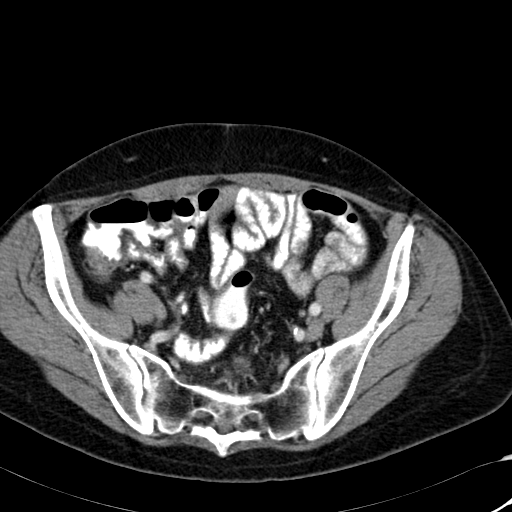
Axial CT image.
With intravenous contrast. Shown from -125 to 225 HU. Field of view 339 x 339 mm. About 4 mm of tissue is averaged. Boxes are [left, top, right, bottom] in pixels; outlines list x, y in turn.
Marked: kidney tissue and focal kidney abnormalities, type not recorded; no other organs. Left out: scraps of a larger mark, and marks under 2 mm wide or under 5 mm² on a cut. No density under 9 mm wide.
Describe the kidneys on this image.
No kidney is on this slice, which lies roughly 9 cm below the level of the kidney.